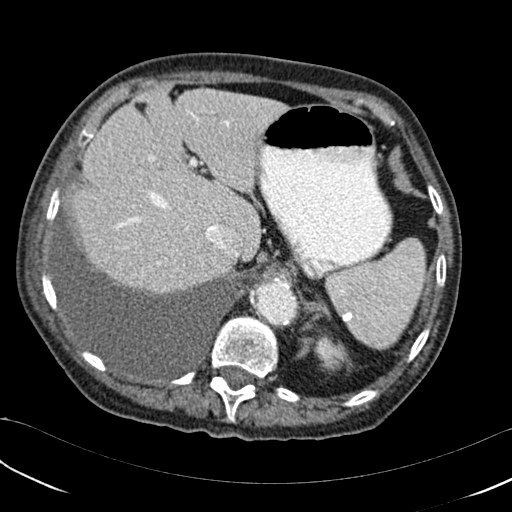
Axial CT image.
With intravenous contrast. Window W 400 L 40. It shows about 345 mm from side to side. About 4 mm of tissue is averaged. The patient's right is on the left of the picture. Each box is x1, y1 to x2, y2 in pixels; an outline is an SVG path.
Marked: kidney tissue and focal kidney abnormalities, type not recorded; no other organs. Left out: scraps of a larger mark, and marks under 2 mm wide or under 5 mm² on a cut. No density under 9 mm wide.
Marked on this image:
No right kidney on this image. Left kidney tissue: outline M319 340H329L333 344H335L336 346L338 344L339 346H343L344 351L346 352V361L342 362L338 367L326 368L324 362L318 356V341Z, at the level of its upper pole.
The left kidney shows no marked abnormality here.